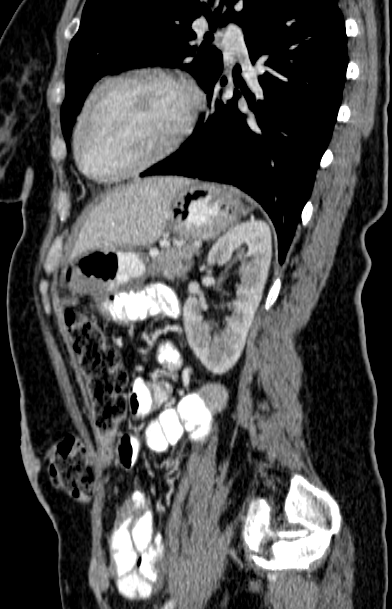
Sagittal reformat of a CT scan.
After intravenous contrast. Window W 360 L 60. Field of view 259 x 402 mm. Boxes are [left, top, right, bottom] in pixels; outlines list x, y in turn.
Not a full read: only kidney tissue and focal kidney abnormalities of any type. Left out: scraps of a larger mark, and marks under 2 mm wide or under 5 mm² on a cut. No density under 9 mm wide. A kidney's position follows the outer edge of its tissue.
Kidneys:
Left kidney tissue: [181, 218, 273, 377].
No abnormality is recorded in the left kidney on this cut.